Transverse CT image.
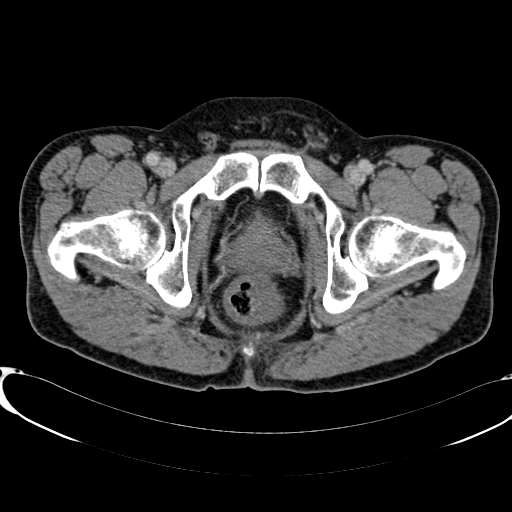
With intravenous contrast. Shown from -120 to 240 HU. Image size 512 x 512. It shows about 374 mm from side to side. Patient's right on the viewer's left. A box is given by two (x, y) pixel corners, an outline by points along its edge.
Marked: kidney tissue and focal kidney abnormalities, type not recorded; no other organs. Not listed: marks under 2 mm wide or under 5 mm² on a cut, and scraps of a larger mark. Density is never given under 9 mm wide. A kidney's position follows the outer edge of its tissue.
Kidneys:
The slice lies below the level of the kidneys, by about 21 cm; no kidney tissue is cut.